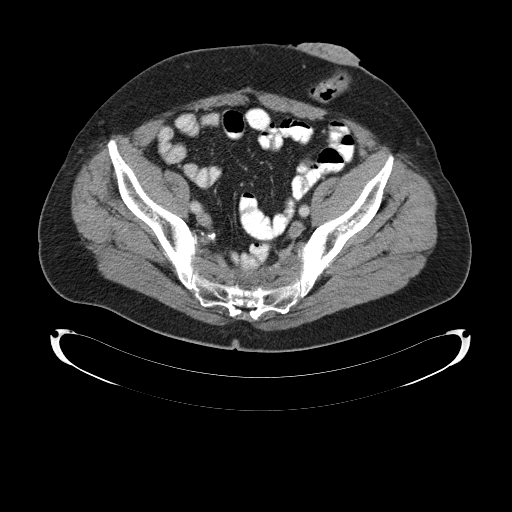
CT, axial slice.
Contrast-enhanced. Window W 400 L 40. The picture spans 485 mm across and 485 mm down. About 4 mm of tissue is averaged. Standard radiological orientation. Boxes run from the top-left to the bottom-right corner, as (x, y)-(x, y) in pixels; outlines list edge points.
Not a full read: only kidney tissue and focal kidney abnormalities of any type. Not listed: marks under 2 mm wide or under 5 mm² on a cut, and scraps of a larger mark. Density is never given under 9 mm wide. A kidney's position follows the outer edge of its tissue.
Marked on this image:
This slice is about 10 cm below the level of the kidneys and shows no kidney.